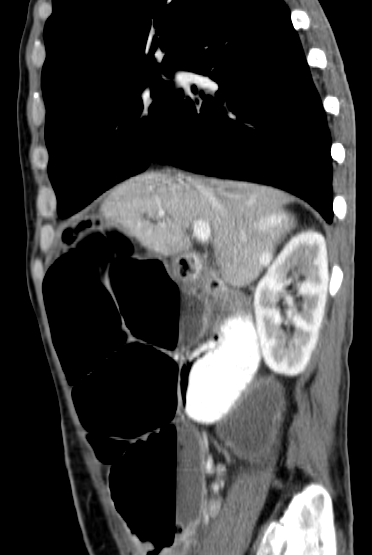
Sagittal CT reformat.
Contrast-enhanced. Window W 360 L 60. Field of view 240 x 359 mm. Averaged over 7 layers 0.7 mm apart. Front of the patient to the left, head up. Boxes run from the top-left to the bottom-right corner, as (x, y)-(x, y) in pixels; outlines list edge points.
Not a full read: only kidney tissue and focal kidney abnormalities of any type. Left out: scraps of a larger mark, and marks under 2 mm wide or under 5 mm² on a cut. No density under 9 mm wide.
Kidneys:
Right kidney (253, 226)-(330, 378).
The right kidney shows no marked lesion here.